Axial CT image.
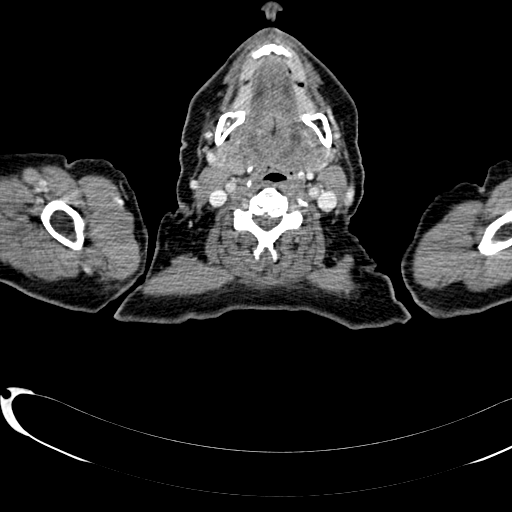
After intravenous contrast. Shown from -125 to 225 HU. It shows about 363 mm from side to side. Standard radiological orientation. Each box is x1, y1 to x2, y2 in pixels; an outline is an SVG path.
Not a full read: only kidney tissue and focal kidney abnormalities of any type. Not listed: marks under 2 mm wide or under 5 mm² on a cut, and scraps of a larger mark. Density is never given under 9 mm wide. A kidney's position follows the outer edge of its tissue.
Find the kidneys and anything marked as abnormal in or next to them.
No kidney is on this slice, which lies roughly 30 cm above the level of the kidneys.